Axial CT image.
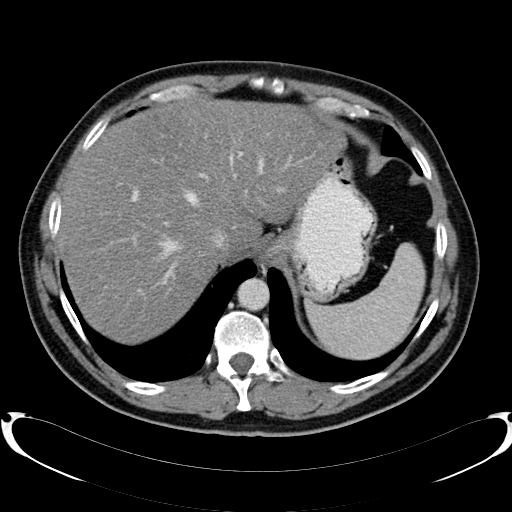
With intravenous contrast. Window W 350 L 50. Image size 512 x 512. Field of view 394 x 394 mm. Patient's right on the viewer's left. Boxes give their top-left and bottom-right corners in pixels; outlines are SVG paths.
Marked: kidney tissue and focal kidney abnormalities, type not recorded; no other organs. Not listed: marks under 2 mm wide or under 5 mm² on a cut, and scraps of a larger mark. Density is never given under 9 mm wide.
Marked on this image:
No kidney is on this slice, which lies roughly 4 cm above the level of the kidneys.